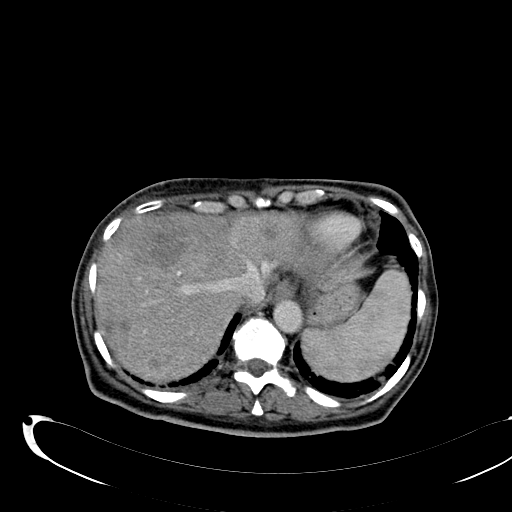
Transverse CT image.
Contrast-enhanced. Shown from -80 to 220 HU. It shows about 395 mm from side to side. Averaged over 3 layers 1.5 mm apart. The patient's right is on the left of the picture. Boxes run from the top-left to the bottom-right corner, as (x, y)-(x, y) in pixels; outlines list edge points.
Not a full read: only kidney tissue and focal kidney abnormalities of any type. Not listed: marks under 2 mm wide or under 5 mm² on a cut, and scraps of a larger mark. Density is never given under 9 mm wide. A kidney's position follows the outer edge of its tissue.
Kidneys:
The slice lies above the level of the kidneys, by less than 3 cm; no kidney tissue is cut.